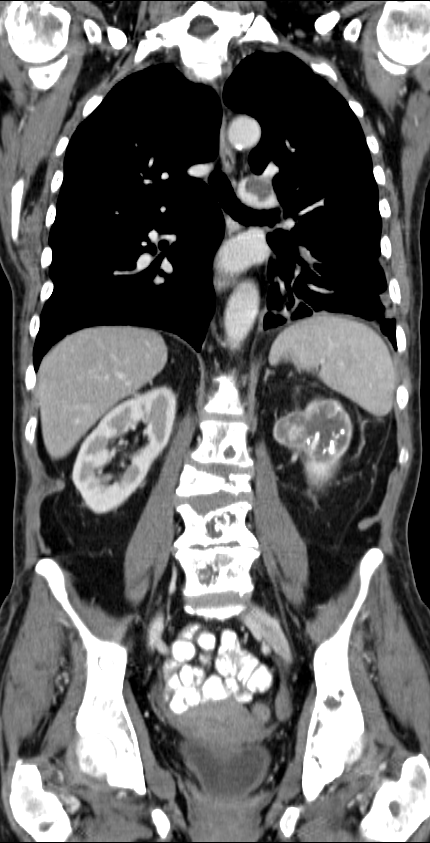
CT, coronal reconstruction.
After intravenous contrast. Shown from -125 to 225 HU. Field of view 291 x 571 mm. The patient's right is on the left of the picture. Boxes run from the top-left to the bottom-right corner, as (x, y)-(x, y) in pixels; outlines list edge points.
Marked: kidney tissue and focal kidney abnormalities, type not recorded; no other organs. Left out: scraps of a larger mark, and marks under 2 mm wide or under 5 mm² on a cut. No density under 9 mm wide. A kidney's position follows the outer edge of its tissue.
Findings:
Right kidney tissue: (71, 386)-(178, 516). Left kidney tissue: in two parts, outline (291, 447) (300, 447) (301, 450) (307, 454) (310, 458) (321, 462) (327, 462) (334, 459) (346, 448) (347, 454) (344, 460) (338, 465) (336, 472) (334, 474) (332, 474) (327, 480) (324, 482) (312, 482) (305, 469) (304, 464) (293, 454) (293, 452) (290, 449) and outline (326, 397) (330, 398) (332, 402) (322, 405) (320, 407) (319, 413) (317, 414) (296, 414) (295, 412) (307, 405) (312, 403) (316, 403) (321, 399).
| Finding | Site and notes | Size | Density | Location |
|---|---|---|---|---|
| lesion, left kidney | - | 5.3 x 4.0 cm | about 75 HU inside, close to the kidney tissue beside it (about 90 HU), with spots above 300 HU | outline (331, 402) (337, 402) (342, 406) (343, 408) (341, 413) (345, 415) (345, 419) (351, 425) (349, 429) (350, 436) (347, 442) (347, 446) (335, 459) (328, 462) (319, 462) (309, 458) (301, 451) (301, 448) (285, 446) (275, 440) (273, 437) (274, 424) (283, 416) (286, 416) (288, 414) (315, 414) (320, 410) (320, 406) (322, 404) |
No focal abnormality is marked in the right kidney on this image.